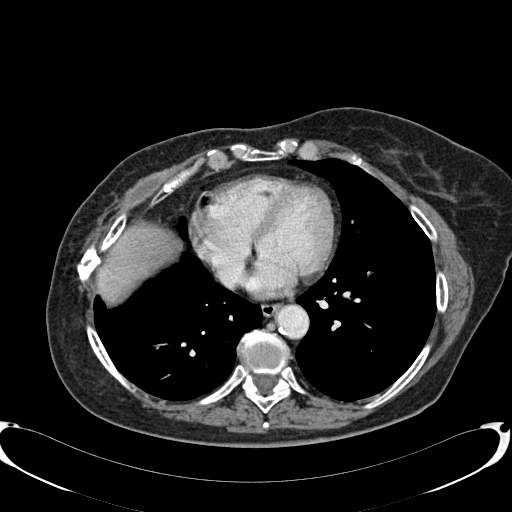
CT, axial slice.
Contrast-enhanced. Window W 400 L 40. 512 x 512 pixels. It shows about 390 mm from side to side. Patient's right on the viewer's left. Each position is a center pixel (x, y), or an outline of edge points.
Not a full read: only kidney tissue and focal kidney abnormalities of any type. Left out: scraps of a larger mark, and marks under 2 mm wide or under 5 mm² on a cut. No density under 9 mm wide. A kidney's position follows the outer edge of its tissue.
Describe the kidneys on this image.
No kidney is on this slice, which lies roughly 10 cm above the level of the kidney.